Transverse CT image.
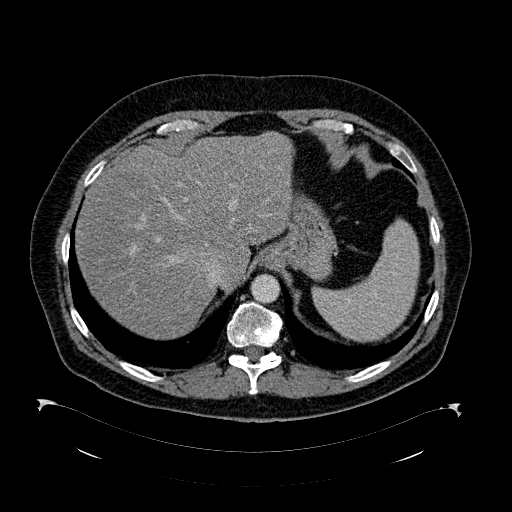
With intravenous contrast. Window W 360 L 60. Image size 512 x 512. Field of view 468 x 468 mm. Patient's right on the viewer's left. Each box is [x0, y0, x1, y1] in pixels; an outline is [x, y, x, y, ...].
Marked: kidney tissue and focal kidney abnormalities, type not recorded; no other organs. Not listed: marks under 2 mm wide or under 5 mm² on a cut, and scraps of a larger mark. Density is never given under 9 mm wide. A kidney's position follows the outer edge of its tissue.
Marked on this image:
The slice lies above the level of the kidneys, by roughly 4 cm; no kidney tissue is cut.